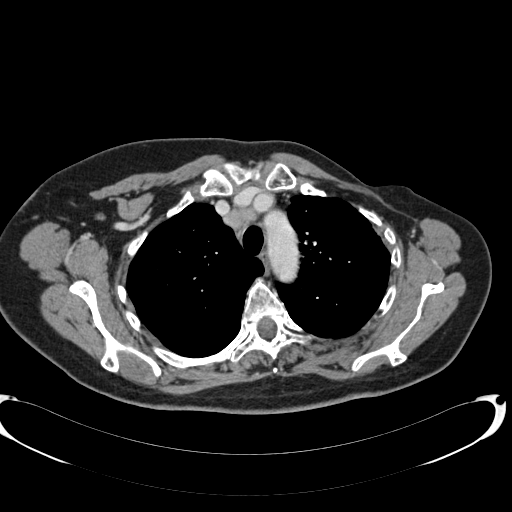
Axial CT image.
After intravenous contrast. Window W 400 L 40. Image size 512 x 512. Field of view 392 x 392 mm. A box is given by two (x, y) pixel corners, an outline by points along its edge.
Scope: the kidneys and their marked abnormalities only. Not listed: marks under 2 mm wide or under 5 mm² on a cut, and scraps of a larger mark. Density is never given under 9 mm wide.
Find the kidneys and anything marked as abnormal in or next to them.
The slice lies above the level of the kidneys, by about 21 cm; no kidney tissue is cut.